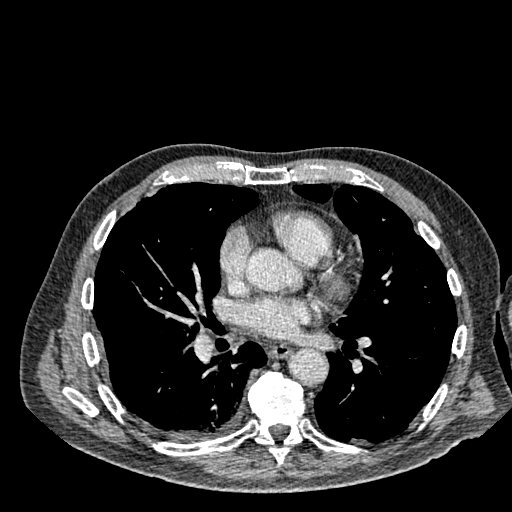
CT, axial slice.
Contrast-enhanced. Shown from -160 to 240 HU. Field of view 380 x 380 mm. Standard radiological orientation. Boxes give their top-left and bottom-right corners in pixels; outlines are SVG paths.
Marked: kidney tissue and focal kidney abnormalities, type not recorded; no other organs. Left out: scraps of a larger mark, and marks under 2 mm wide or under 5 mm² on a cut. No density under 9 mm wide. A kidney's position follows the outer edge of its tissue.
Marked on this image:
This slice is roughly 13 cm above the level of the kidney and shows no kidney.